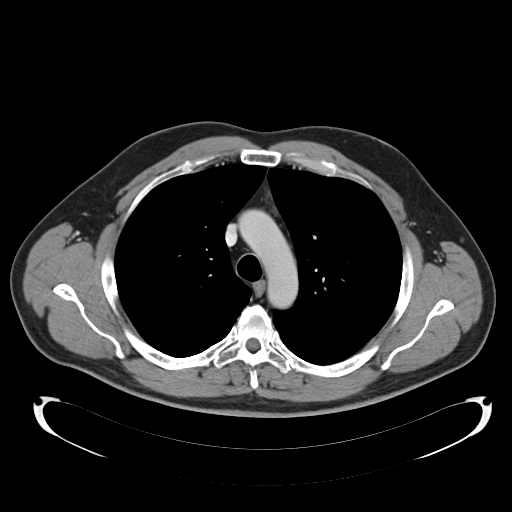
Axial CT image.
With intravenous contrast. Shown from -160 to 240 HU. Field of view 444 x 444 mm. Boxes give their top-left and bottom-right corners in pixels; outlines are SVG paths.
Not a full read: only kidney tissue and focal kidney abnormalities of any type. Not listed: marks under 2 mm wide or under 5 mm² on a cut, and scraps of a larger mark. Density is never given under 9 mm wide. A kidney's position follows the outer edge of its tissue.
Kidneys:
No kidney is on this slice, which lies about 21 cm above the level of the kidneys.